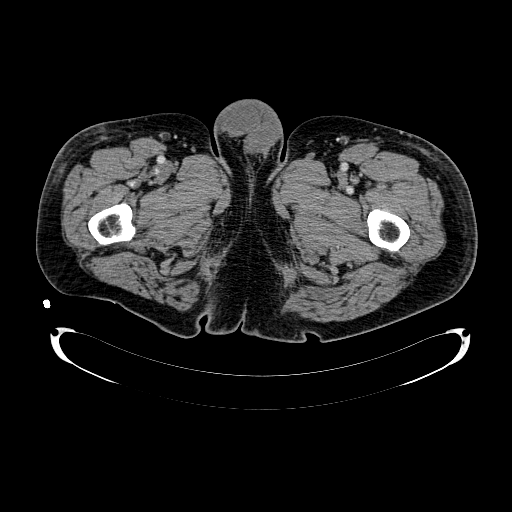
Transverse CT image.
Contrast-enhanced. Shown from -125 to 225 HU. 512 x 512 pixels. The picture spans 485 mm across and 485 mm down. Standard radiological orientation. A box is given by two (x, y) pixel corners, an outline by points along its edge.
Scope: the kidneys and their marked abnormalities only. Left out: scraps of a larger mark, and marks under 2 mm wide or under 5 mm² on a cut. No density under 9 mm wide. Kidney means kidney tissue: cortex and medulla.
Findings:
No kidney is on this slice, which lies roughly 24 cm below the level of the kidneys.